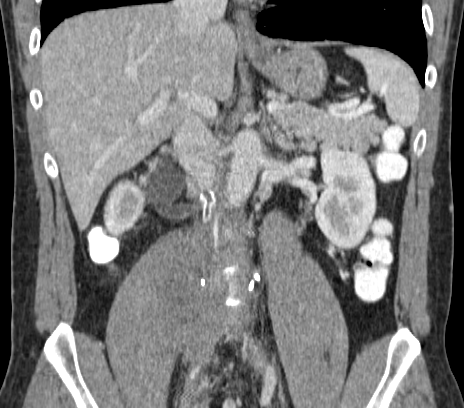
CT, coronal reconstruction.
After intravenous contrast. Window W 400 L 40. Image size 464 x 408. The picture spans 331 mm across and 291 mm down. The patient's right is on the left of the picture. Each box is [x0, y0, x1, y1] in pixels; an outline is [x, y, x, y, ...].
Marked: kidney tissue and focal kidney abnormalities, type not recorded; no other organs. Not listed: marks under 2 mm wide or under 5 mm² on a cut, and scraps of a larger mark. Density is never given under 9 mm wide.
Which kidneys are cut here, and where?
Right kidney tissue: outline [121, 181, 125, 181, 126, 183, 134, 183, 139, 187, 143, 187, 145, 191, 145, 202, 143, 205, 141, 217, 134, 227, 125, 232, 122, 236, 114, 236, 107, 231, 104, 222, 104, 208, 111, 190]. Left kidney tissue: outline [323, 147, 336, 147, 338, 149, 344, 149, 347, 151, 361, 152, 364, 156, 365, 162, 370, 169, 371, 176, 374, 179, 375, 194, 377, 196, 377, 210, 368, 229, 367, 235, 361, 244, 356, 248, 337, 248, 334, 244, 330, 244, 325, 235, 320, 231, 320, 228, 315, 217, 316, 205, 319, 201, 320, 194, 325, 188, 322, 170].
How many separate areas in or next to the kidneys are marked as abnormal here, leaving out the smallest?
None.
No abnormality is recorded in either kidney on this cut.